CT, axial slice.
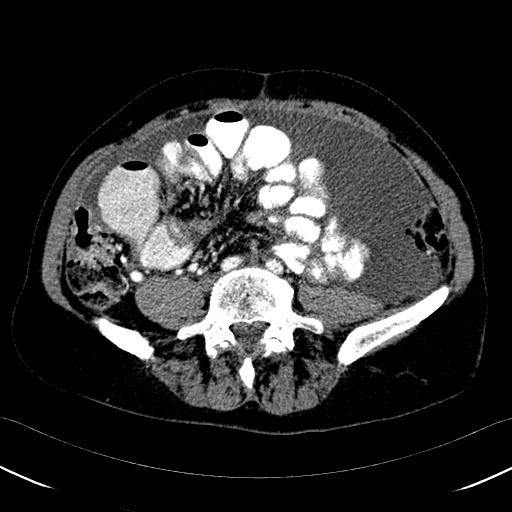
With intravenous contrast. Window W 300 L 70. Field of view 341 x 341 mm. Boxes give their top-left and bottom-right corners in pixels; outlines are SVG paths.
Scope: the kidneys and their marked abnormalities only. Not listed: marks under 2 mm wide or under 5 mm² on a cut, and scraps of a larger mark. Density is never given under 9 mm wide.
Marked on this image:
The slice lies below the level of the kidneys, by roughly 5 cm; no kidney tissue is cut.